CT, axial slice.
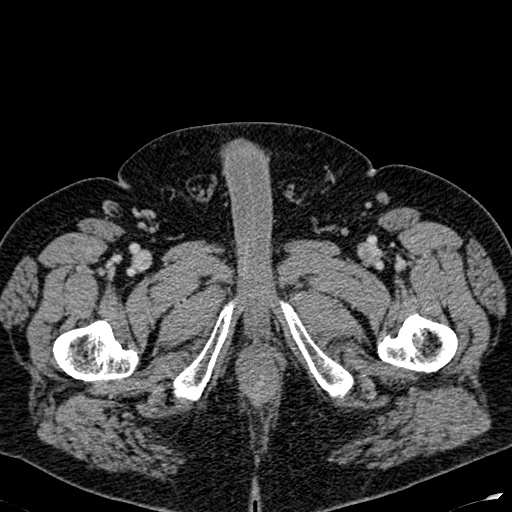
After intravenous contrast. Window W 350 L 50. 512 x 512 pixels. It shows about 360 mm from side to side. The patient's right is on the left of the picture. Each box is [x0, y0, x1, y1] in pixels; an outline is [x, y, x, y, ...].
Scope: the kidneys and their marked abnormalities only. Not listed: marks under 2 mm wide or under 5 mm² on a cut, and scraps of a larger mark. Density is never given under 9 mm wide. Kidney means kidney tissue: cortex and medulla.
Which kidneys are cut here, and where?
The slice lies below the level of the kidneys, by roughly 25 cm; no kidney tissue is cut.
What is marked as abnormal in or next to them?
None.